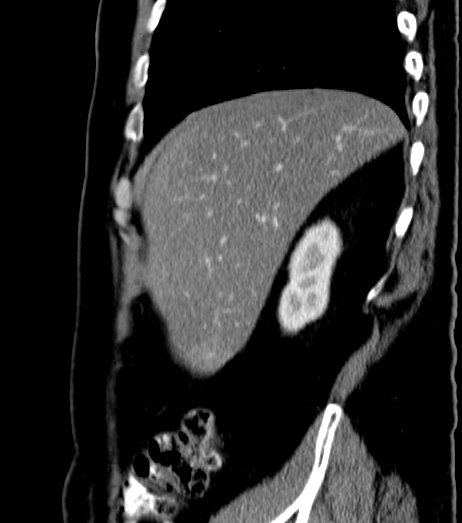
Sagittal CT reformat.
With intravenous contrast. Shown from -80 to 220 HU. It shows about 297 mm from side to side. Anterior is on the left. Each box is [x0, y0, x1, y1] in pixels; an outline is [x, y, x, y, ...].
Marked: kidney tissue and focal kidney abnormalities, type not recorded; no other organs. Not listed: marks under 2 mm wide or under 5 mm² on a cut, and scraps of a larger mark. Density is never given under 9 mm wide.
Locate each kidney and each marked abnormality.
Right kidney [277, 220, 342, 332].